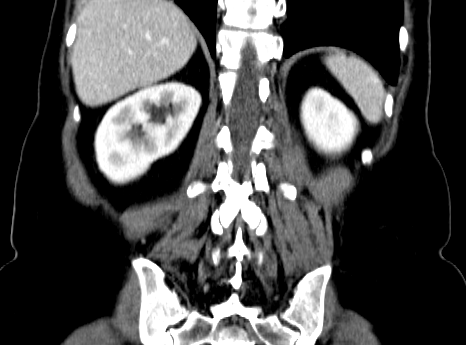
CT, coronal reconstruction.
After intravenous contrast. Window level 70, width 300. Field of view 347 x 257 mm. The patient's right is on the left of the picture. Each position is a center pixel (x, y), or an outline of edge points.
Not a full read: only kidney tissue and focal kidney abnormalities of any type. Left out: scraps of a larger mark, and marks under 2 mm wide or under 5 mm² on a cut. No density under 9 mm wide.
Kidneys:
Right kidney tissue: outline (173, 81) (179, 81) (190, 87) (193, 87) (200, 94) (200, 108) (193, 120) (193, 123) (188, 133) (178, 147) (171, 154) (166, 155) (161, 159) (157, 159) (150, 165) (143, 174) (135, 179) (123, 183) (114, 182) (109, 179) (101, 171) (99, 167) (96, 159) (95, 149) (96, 134) (104, 116) (111, 107) (121, 99) (124, 99) (147, 87) (154, 87) (162, 83). Left kidney tissue: outline (314, 87) (319, 87) (327, 91) (333, 97) (338, 99) (354, 115) (357, 120) (357, 134) (352, 144) (342, 152) (337, 152) (335, 154) (323, 152) (315, 146) (306, 134) (302, 121) (302, 106) (306, 94).
No focal abnormality is marked in either kidney on this image.